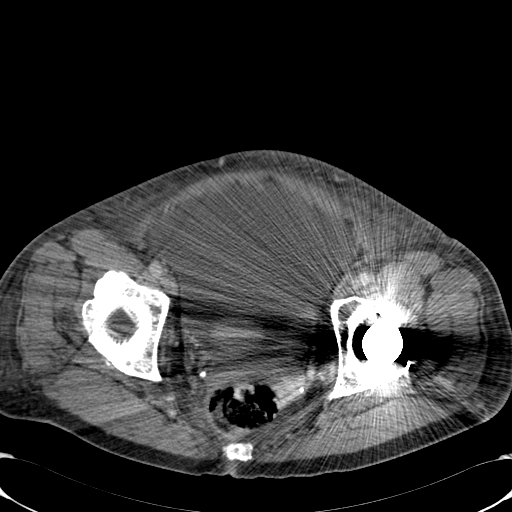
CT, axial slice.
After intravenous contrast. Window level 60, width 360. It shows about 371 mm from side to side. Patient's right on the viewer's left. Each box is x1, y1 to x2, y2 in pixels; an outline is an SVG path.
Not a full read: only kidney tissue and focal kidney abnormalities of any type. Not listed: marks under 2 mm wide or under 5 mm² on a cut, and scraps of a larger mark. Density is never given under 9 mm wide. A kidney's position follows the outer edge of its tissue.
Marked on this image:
No kidney is on this slice, which lies about 14 cm below the level of the kidneys.